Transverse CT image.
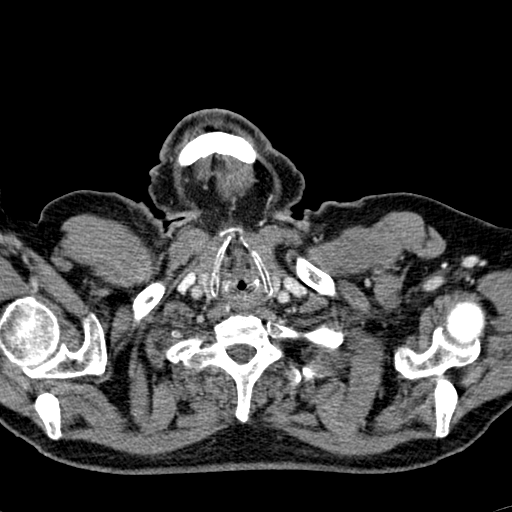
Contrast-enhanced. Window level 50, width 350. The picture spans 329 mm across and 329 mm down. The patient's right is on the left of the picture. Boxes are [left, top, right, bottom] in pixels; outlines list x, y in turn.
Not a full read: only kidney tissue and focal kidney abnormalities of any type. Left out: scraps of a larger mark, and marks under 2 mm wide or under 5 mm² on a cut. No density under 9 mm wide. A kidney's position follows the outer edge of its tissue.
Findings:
No kidney is on this slice, which lies roughly 23 cm above the level of the kidneys.